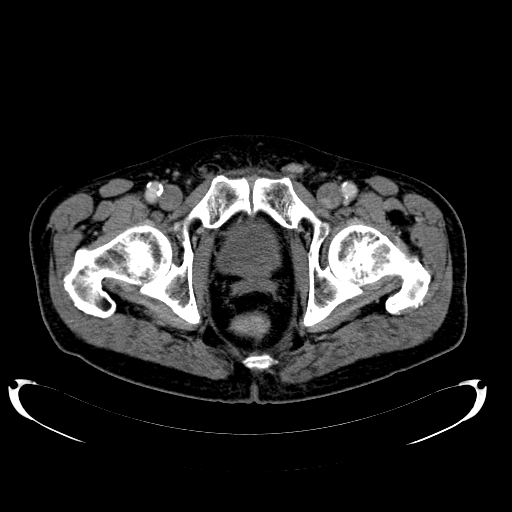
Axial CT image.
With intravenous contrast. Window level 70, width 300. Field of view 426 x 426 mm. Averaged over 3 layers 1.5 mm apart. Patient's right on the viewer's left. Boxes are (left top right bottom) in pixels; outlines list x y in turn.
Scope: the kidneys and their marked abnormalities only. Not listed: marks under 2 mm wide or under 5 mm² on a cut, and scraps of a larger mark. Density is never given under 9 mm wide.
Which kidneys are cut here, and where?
No kidney is on this slice, which lies about 17 cm below the level of the kidneys.
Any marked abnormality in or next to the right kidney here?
No.
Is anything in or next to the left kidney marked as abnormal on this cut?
No.